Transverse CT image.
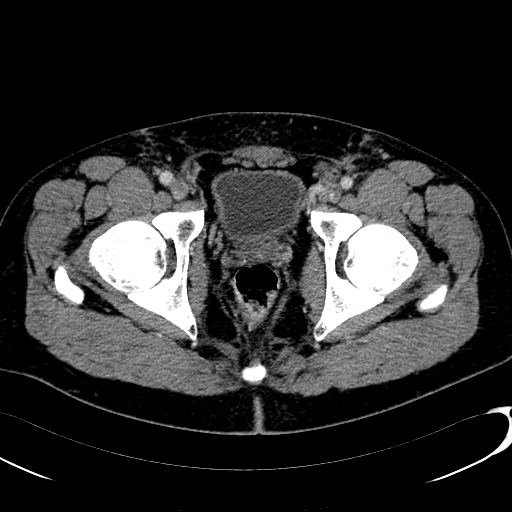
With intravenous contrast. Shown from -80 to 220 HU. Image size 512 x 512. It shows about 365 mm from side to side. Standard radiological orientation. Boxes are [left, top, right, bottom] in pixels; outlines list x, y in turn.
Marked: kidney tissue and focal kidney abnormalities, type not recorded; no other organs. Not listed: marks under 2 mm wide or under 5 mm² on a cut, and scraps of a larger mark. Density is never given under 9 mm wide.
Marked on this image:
No kidney is on this slice, which lies about 20 cm below the level of the kidneys.